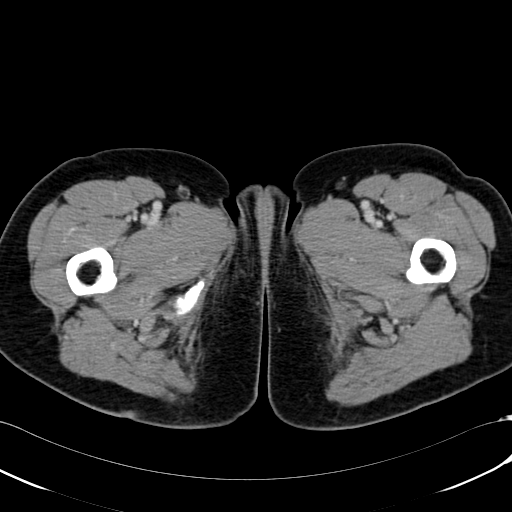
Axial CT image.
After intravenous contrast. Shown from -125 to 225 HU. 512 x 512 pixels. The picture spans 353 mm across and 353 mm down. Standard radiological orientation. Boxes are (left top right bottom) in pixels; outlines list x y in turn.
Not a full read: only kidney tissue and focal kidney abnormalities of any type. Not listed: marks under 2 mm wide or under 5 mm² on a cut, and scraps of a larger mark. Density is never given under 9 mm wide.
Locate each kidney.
No kidney is on this slice, which lies about 24 cm below the level of the kidneys.
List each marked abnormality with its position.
None.